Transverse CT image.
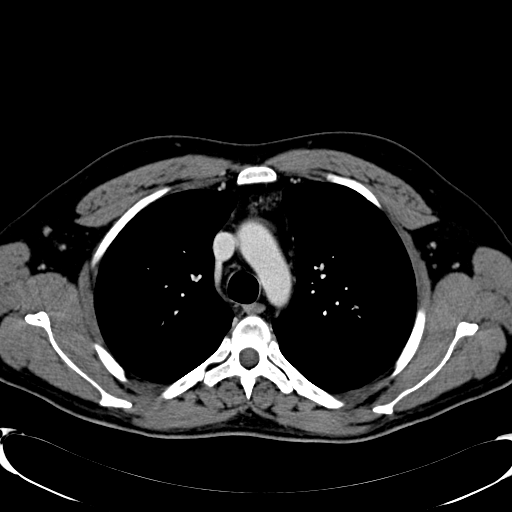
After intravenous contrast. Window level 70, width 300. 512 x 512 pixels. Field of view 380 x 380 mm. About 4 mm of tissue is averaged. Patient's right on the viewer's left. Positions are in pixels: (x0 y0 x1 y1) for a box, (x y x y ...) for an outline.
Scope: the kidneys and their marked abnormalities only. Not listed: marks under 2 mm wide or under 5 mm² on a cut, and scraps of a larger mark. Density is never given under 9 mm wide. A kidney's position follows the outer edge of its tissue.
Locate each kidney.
No kidney is on this slice, which lies about 18 cm above the level of the kidneys.
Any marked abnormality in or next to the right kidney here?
No.
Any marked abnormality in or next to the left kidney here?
No.